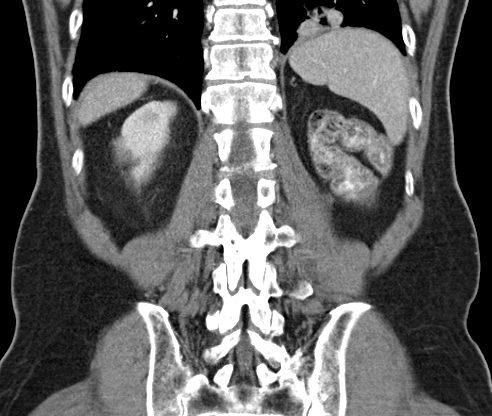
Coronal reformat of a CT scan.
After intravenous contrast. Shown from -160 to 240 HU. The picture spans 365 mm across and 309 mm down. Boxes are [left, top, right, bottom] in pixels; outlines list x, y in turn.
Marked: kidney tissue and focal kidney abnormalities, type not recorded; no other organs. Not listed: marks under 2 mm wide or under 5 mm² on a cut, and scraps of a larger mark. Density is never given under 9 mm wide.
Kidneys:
Right kidney tissue: outline [154, 101, 174, 105, 175, 111, 168, 118, 168, 141, 162, 150, 158, 153, 156, 166, 151, 171, 148, 177, 142, 181, 134, 181, 132, 179, 132, 171, 139, 164, 133, 161, 130, 156, 126, 156, 120, 150, 119, 142, 123, 137, 123, 126, 126, 120, 136, 111, 146, 104]. No left kidney on this image.
The right kidney shows no marked lesion here.